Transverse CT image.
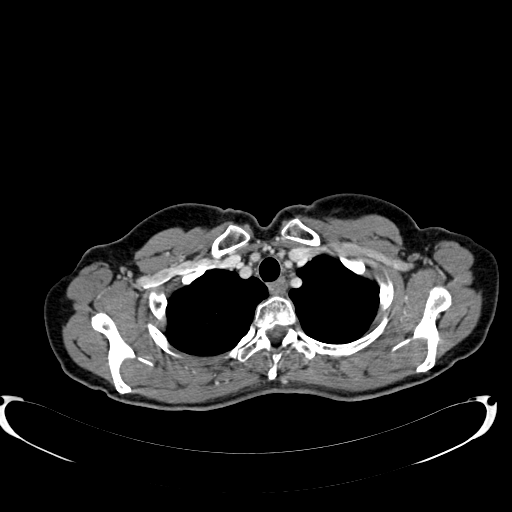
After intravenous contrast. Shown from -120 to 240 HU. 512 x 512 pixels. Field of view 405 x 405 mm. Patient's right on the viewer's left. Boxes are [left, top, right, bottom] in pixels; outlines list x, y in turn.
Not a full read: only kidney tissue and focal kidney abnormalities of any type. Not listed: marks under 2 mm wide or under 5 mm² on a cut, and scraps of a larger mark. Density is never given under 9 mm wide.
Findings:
This slice is roughly 24 cm above the level of the kidney and shows no kidney.